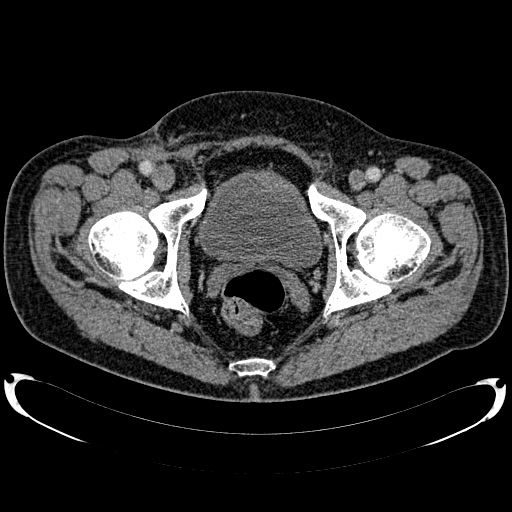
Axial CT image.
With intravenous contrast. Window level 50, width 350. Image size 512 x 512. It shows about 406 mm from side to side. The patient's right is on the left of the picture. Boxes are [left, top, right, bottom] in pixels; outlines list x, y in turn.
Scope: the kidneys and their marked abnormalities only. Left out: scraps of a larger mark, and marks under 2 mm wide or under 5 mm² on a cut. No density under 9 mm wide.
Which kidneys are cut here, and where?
No kidney is on this slice, which lies roughly 18 cm below the level of the kidneys.
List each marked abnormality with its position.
None.